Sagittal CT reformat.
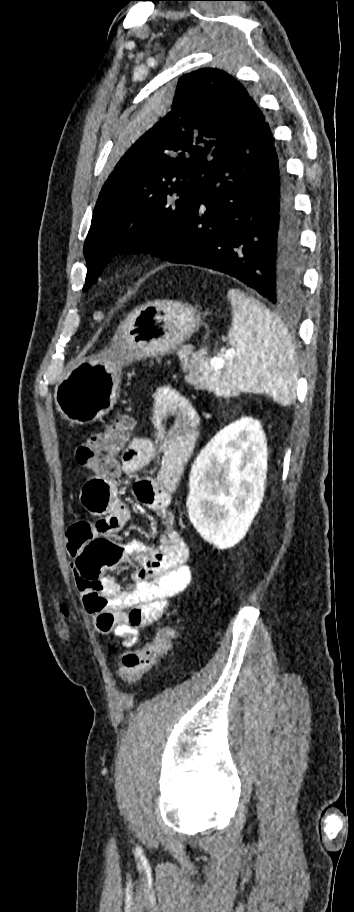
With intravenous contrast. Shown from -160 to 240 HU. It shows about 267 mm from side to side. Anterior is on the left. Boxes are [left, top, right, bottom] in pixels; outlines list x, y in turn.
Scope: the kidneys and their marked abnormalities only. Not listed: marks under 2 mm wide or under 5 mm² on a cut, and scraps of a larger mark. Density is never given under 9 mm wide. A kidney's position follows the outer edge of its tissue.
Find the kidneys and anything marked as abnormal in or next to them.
Left kidney [185, 417, 269, 550].
No focal abnormality is marked in the left kidney on this image.